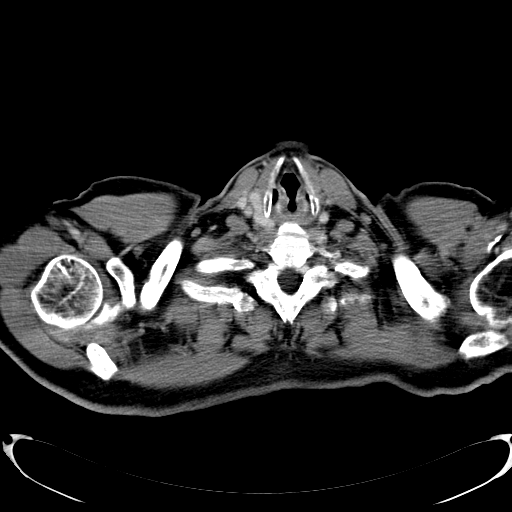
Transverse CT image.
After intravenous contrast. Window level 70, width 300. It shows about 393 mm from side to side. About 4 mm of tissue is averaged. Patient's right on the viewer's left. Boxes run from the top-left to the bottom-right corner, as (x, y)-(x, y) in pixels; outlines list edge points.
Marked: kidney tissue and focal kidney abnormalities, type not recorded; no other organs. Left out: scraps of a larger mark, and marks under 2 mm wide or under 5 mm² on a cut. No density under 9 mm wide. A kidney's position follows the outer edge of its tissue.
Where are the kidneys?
The slice lies above the level of the kidneys, by about 30 cm; no kidney tissue is cut.
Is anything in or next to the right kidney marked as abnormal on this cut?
No.
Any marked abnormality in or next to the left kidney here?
No.